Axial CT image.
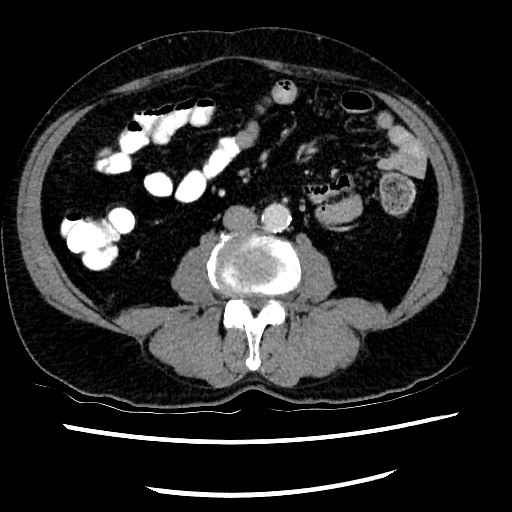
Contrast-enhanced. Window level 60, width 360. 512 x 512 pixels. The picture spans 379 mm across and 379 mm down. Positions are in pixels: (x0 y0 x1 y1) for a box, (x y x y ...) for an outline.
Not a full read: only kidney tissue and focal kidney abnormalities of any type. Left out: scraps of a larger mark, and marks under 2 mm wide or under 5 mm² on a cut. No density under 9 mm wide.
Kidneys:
No kidney is on this slice, which lies less than 3 cm below the level of the kidneys.